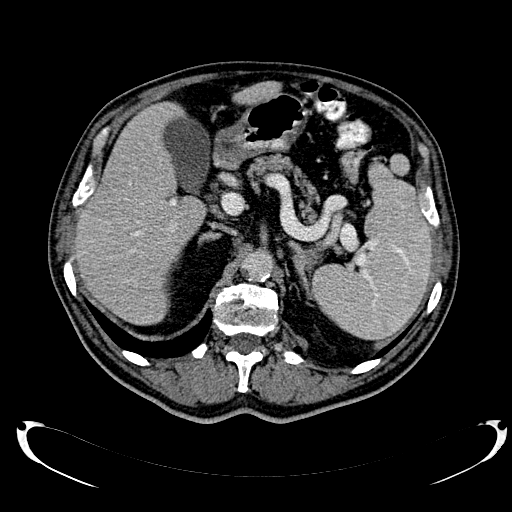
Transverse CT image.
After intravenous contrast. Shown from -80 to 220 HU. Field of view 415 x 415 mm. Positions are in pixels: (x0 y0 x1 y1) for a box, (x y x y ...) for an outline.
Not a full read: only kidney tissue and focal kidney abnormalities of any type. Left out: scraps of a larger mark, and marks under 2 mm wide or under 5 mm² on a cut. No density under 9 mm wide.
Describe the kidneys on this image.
The slice lies above the level of the kidneys, by less than 3 cm; no kidney tissue is cut.